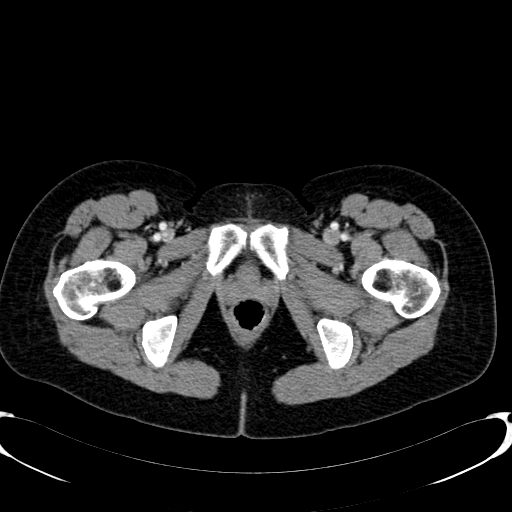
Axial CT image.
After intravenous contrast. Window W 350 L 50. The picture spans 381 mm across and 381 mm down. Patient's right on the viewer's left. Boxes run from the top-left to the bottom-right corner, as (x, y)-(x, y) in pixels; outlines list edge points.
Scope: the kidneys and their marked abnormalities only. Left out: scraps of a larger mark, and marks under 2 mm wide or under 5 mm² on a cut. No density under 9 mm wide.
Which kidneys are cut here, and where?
The slice lies below the level of the kidneys, by about 21 cm; no kidney tissue is cut.
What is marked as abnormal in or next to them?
None.